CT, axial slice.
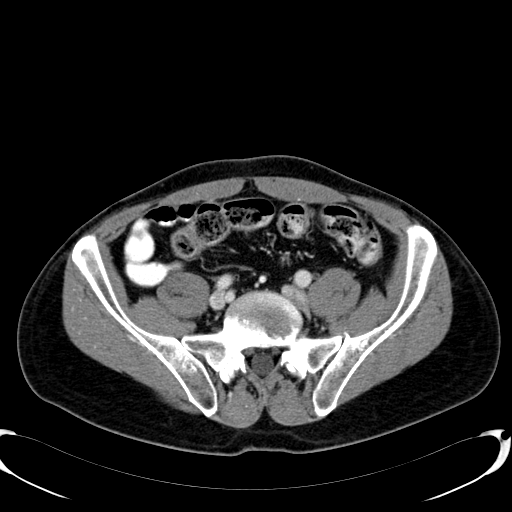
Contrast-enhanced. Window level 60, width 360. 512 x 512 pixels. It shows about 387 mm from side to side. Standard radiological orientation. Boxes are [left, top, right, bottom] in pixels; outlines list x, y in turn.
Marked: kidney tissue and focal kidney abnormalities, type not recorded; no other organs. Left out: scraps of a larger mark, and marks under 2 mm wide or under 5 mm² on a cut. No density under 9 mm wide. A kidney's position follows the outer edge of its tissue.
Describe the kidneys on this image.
The slice lies below the level of the kidney, by about 12 cm; no kidney tissue is cut.